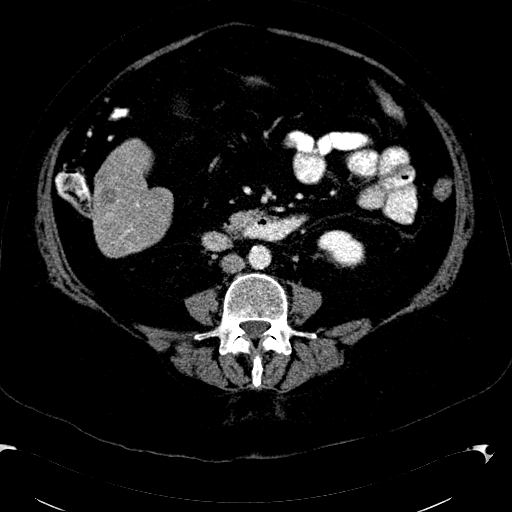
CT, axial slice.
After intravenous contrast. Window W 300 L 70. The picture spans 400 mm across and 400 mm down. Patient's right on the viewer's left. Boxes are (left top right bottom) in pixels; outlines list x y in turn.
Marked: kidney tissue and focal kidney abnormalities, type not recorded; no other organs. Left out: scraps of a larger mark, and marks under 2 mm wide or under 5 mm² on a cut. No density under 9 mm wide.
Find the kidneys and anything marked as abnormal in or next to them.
No right kidney on this image. Left kidney tissue: outline (334 230 348 233 353 239 361 243 362 249 364 250 364 256 362 257 361 261 359 261 355 265 343 264 334 256 333 253 325 250 320 246 320 238 324 234 333 232), cut through its lower pole.
No lesion is recorded in the left kidney on this cut.